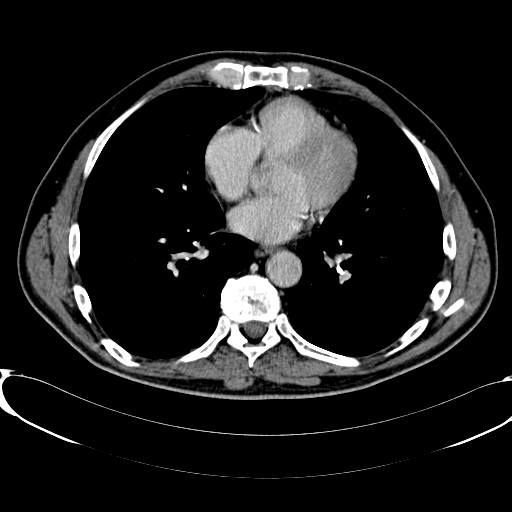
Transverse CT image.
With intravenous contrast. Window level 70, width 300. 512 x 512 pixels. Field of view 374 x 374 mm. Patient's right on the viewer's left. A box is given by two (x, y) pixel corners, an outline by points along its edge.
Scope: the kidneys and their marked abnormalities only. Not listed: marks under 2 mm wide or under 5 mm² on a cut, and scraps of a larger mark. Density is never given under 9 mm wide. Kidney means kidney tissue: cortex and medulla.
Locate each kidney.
The slice lies above the level of the kidneys, by about 9 cm; no kidney tissue is cut.
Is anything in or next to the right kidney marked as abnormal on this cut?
No.
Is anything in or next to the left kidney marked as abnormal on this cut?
No.